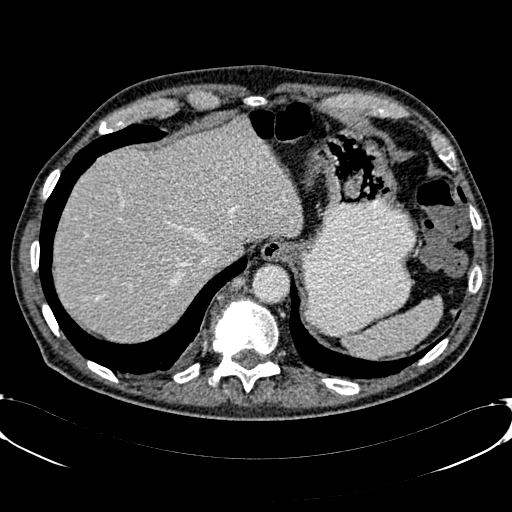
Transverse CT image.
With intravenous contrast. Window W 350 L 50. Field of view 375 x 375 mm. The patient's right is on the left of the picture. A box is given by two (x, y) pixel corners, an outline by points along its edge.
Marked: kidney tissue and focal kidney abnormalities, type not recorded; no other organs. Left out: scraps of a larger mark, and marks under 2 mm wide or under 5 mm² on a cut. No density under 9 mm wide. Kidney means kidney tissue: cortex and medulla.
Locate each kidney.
No kidney is on this slice, which lies about 4 cm above the level of the kidneys.
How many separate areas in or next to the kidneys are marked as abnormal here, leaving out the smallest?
None.